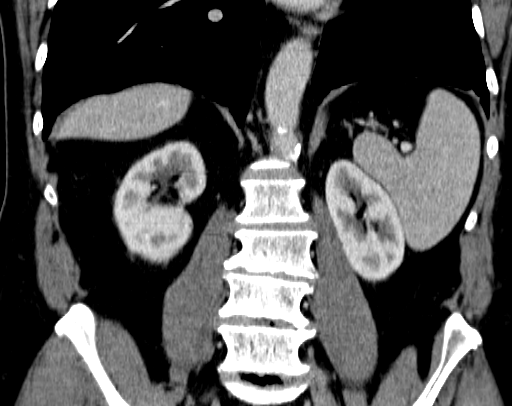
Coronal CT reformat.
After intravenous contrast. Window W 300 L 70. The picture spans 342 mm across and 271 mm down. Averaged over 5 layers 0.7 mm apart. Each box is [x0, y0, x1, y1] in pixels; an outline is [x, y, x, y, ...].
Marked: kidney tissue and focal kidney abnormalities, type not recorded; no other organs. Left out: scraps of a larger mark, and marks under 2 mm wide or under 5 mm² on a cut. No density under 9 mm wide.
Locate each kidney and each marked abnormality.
Right kidney [112, 138, 208, 264]. Left kidney [323, 157, 406, 283].
The right kidney shows no marked abnormality here.